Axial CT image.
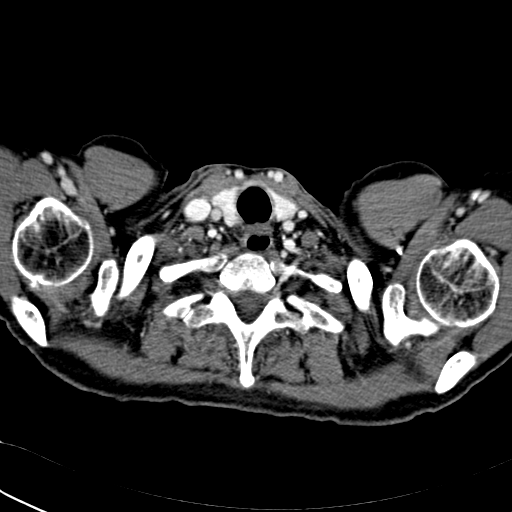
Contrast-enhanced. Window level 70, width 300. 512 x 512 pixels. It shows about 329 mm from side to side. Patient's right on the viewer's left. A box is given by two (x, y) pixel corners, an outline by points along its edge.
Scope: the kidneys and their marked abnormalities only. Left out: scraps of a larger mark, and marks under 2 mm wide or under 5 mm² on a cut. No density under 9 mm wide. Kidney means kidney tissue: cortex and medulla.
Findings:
No kidney is on this slice, which lies about 28 cm above the level of the kidney.